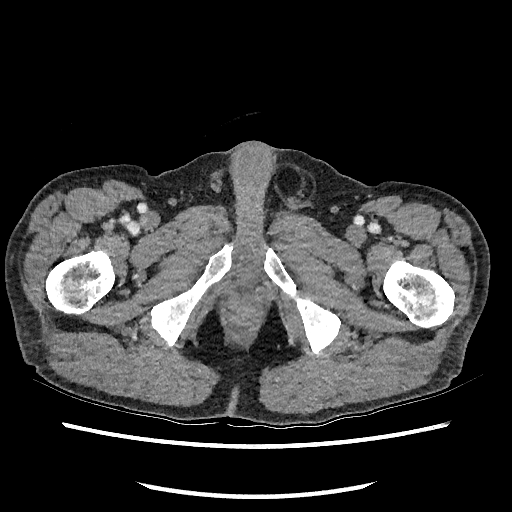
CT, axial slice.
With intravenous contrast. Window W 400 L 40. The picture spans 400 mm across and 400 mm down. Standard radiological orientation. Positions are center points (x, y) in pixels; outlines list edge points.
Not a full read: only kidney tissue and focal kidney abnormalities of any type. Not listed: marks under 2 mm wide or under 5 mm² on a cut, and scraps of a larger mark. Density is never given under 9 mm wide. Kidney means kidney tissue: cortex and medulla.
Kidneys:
The slice lies below the level of the kidneys, by roughly 23 cm; no kidney tissue is cut.